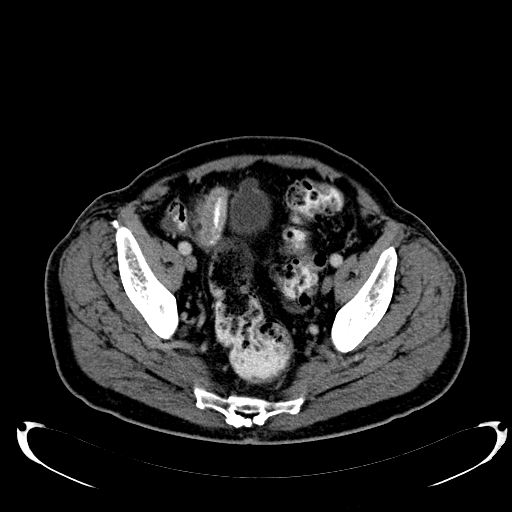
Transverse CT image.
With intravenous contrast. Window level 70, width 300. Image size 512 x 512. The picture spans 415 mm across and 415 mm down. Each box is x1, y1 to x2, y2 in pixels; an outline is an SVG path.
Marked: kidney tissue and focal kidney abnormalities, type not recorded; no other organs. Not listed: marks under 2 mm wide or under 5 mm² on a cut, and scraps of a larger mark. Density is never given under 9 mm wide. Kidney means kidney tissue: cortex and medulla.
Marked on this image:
This slice is about 11 cm below the level of the kidneys and shows no kidney.